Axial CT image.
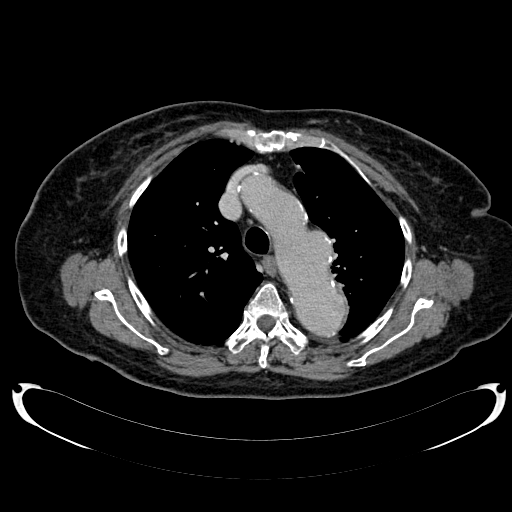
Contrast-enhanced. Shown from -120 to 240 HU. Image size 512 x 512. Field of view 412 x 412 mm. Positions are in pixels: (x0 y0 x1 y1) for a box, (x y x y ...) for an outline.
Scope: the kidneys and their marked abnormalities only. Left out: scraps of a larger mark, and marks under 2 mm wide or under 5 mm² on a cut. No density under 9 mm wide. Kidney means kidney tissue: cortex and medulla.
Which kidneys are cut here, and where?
No kidney is on this slice, which lies about 18 cm above the level of the kidneys.
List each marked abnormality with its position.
None.